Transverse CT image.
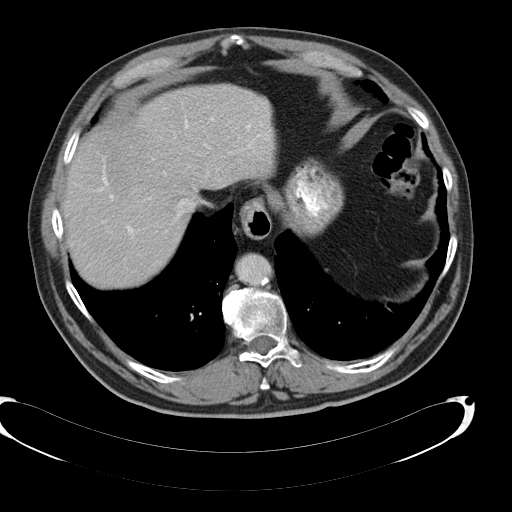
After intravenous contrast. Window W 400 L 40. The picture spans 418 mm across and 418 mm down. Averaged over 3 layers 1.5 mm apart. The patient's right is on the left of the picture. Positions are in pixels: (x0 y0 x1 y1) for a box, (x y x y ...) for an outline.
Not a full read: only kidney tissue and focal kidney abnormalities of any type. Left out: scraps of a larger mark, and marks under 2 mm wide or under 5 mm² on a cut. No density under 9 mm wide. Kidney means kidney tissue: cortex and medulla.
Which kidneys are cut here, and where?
The slice lies above the level of the kidneys, by roughly 6 cm; no kidney tissue is cut.
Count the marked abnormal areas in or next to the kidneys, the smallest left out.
None.